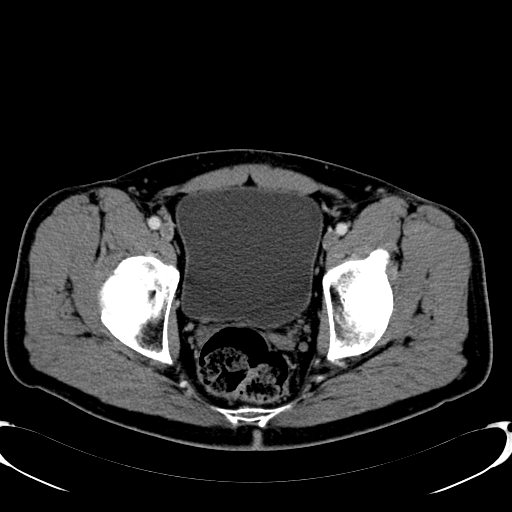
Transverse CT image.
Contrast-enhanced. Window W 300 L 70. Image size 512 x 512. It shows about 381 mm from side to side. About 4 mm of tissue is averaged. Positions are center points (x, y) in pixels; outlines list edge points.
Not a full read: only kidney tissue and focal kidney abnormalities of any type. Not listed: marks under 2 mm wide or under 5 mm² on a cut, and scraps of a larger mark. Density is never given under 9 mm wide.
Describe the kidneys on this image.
No kidney is on this slice, which lies roughly 18 cm below the level of the kidneys.